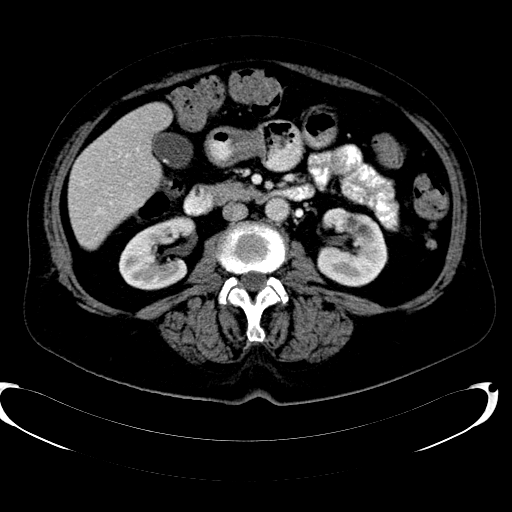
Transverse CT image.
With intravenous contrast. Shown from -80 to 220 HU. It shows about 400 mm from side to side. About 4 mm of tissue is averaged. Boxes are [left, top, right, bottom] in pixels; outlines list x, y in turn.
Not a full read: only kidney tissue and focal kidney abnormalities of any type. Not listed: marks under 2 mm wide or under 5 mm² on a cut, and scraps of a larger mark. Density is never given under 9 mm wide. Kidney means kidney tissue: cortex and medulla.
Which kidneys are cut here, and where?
Right kidney [117, 216, 197, 291]; the slice crosses its mid portion. Left kidney [315, 206, 390, 288], cut through its mid portion.
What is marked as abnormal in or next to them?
The left kidney has a focal abnormality of 8 x 8 mm, anterior part, at [346, 216, 358, 228].
Left renal focal abnormality, at [357, 225, 368, 236]; seen only at its margin on this cut.
The right kidney shows no marked focal abnormality here.